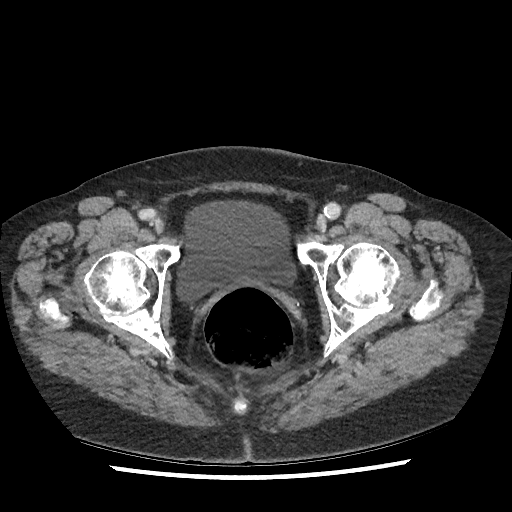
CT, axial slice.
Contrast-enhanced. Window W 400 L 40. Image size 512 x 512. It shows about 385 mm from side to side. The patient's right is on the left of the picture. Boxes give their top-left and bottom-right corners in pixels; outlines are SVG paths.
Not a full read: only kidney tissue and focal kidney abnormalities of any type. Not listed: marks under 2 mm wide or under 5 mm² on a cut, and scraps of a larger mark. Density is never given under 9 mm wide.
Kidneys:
This slice is roughly 18 cm below the level of the kidneys and shows no kidney.